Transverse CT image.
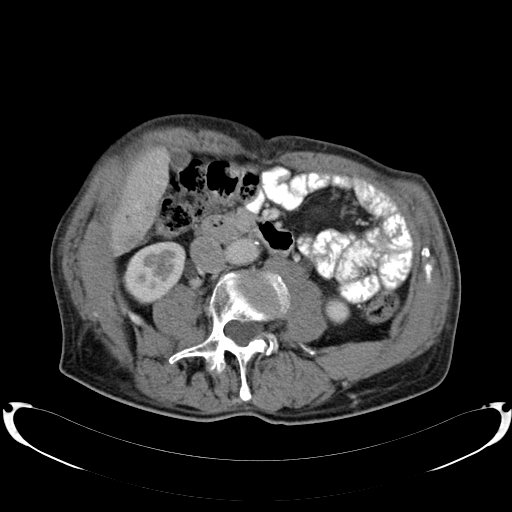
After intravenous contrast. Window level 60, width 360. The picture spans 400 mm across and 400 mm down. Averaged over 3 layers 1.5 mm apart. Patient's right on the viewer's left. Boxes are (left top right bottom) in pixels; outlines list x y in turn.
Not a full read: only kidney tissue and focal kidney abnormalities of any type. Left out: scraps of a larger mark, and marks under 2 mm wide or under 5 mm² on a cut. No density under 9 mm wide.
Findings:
Right kidney (122 240 188 305); the slice crosses its lower pole. Left kidney tissue: (324 296 351 326), at the level of its lower pole.
No focal lesion is recorded in either kidney on this cut.